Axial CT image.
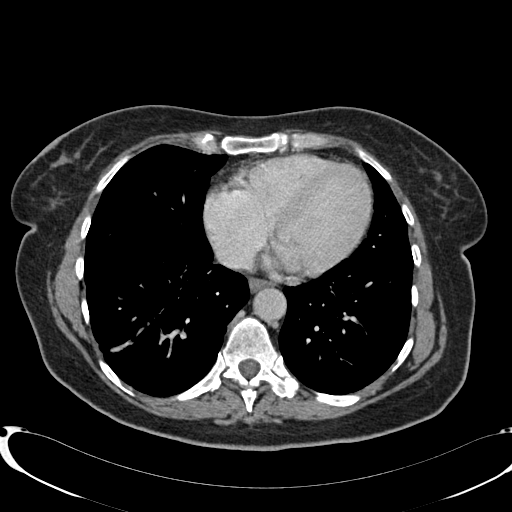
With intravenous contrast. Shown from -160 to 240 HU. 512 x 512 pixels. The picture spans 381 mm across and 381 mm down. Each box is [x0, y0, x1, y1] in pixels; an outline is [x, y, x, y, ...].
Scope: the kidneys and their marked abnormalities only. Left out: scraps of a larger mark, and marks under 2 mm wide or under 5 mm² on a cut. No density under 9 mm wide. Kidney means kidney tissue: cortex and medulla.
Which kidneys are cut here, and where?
The slice lies above the level of the kidneys, by roughly 7 cm; no kidney tissue is cut.
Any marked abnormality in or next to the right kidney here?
No.
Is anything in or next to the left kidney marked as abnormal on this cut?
No.